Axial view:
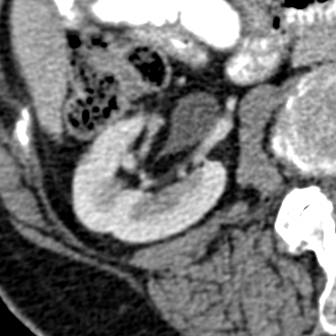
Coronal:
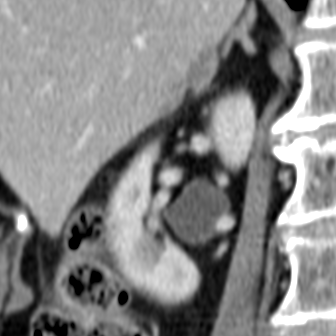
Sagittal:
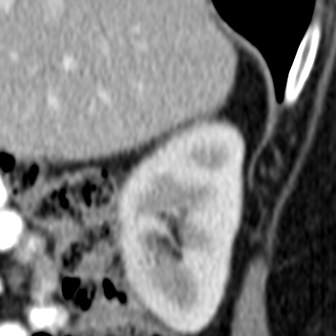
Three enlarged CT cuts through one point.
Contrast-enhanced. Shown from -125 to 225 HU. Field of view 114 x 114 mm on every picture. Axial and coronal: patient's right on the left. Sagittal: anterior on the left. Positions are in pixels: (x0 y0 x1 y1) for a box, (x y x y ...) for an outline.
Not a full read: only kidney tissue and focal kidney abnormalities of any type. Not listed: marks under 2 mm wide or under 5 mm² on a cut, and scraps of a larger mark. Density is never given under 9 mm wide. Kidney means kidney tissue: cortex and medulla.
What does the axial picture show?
Right kidney (69 113 228 245), cut through its middle third.
No focal lesion is recorded in the right kidney on this cut.
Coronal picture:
Right kidney tissue: in two parts, outline (150 143 155 143 156 158 149 178 149 190 145 197 143 231 148 237 160 240 162 244 171 242 180 248 195 265 198 276 196 290 192 294 191 299 174 308 149 298 141 291 131 289 121 281 114 250 108 237 108 213 113 192 119 183 120 178 125 174 126 169 131 165 132 161) and outline (236 93 244 94 254 105 255 133 248 157 242 166 228 167 223 162 219 152 209 141 210 117 211 112 218 102 228 95).
No focal lesion is recorded in the right kidney on this cut.
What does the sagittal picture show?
Right kidney tissue: (115 123 248 335).
No focal abnormality is marked in the right kidney on this image.